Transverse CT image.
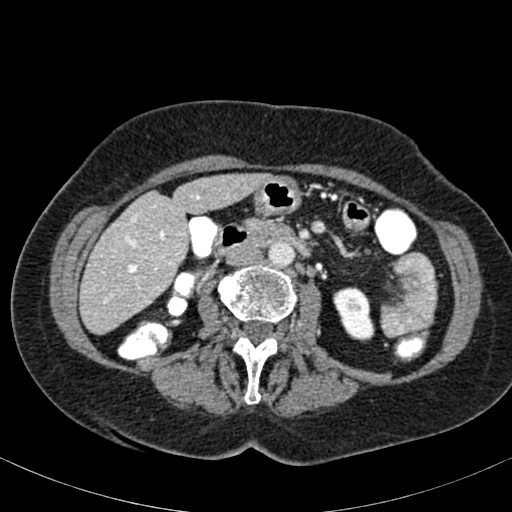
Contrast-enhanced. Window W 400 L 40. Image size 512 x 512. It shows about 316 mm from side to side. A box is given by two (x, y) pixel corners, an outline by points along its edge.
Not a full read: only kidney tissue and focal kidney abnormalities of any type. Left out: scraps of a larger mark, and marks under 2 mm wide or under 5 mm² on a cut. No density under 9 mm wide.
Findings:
The right kidney is not seen on this cut. Left kidney tissue: (332, 286)-(376, 342), at the level of its lower third.
The left kidney shows no marked lesion here.